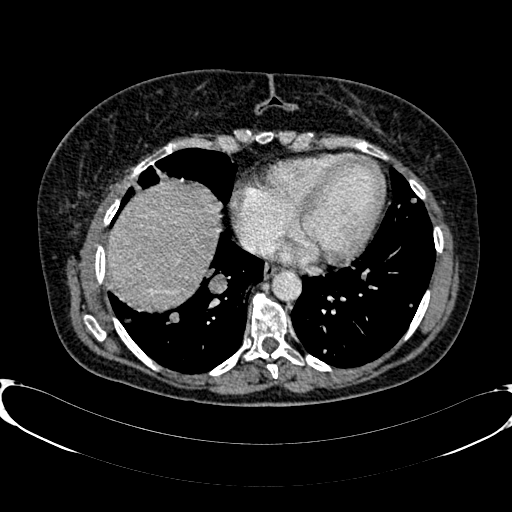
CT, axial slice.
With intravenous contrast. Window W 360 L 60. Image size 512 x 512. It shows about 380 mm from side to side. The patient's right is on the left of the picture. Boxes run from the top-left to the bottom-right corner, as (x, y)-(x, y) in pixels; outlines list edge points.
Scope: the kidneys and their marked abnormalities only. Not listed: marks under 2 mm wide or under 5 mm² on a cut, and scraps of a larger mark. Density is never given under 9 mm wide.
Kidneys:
No kidney is on this slice, which lies roughly 6 cm above the level of the kidneys.